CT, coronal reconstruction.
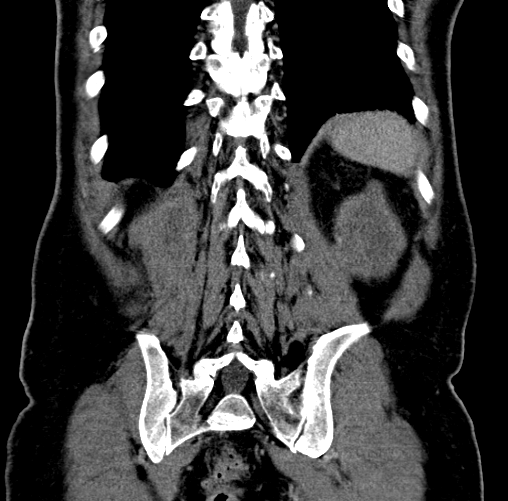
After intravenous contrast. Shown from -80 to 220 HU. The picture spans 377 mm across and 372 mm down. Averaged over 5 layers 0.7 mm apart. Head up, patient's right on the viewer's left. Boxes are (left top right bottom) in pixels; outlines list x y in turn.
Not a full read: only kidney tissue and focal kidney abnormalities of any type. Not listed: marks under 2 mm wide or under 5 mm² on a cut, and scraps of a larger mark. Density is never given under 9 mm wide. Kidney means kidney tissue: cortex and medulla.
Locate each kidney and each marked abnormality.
The right kidney is not seen on this cut. Left kidney tissue: outline (372 182 380 183 384 191 389 195 391 207 400 220 403 227 403 240 400 255 393 268 388 273 384 275 359 275 339 255 336 239 340 212 345 200 354 193 367 191 370 183).
No focal lesion is recorded in the left kidney on this cut.